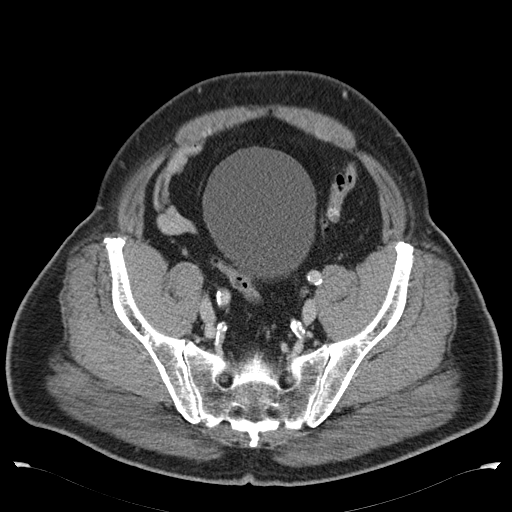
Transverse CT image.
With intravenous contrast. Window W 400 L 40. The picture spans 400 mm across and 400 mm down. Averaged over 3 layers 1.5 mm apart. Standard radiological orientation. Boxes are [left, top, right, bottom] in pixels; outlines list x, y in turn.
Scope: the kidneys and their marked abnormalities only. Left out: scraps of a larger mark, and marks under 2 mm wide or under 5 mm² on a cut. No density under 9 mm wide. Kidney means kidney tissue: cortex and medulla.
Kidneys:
The slice lies below the level of the kidneys, by about 10 cm; no kidney tissue is cut.